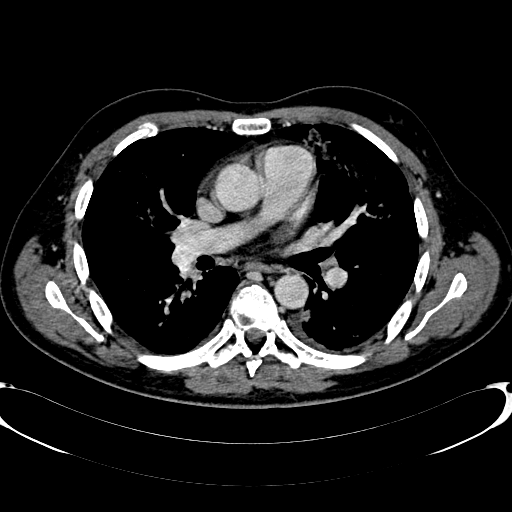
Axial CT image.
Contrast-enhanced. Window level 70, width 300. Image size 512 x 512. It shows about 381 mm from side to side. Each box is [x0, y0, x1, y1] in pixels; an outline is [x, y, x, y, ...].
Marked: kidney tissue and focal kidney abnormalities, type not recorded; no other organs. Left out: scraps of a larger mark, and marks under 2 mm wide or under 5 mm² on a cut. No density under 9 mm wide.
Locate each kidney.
No kidney is on this slice, which lies about 12 cm above the level of the kidneys.
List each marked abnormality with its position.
None.